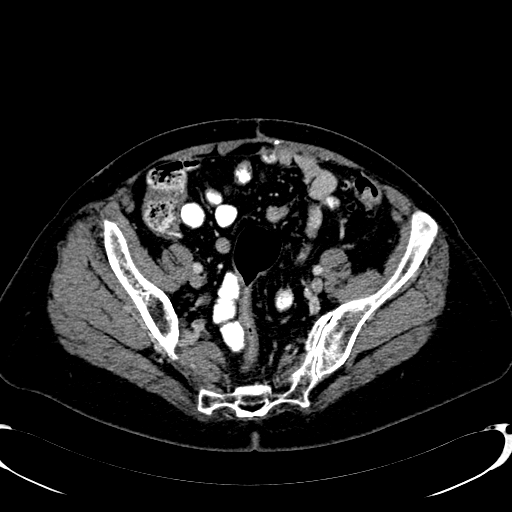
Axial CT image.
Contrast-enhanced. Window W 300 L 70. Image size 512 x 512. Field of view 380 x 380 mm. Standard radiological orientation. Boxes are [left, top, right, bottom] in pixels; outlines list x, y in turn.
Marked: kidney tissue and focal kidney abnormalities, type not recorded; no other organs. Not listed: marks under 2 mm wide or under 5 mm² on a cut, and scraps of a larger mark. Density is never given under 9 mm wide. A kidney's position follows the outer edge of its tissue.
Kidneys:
No kidney is on this slice, which lies roughly 9 cm below the level of the kidneys.